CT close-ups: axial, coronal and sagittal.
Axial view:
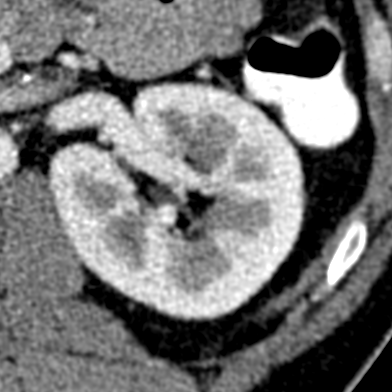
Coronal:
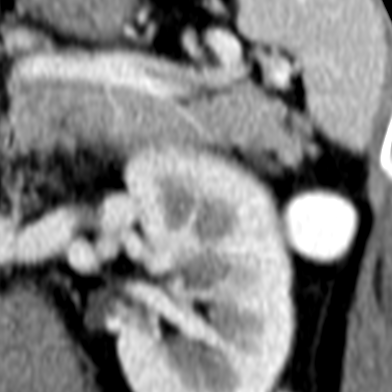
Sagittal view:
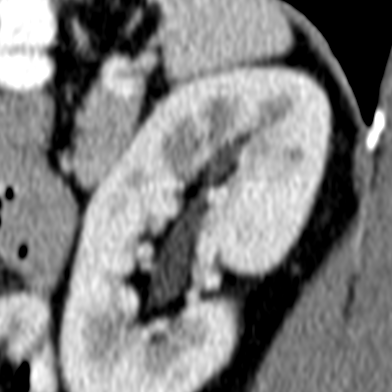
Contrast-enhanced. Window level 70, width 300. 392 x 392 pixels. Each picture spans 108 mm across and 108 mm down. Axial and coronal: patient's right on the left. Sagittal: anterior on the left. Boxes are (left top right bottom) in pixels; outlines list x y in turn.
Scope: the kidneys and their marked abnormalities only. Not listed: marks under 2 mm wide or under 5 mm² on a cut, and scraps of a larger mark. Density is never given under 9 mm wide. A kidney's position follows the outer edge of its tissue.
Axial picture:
Left kidney tissue: (45 80 307 321); the slice crosses its middle third.
No focal abnormality is marked in the left kidney on this image.
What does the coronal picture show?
Left kidney tissue: (115 145 298 391) (partly outside the picture).
The left kidney shows no marked abnormality here.
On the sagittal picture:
The left renal parenchyma is at (56 64 336 391).
The left kidney shows no marked abnormality here.